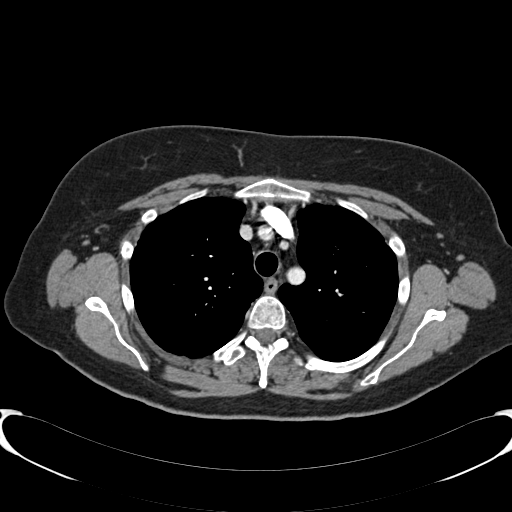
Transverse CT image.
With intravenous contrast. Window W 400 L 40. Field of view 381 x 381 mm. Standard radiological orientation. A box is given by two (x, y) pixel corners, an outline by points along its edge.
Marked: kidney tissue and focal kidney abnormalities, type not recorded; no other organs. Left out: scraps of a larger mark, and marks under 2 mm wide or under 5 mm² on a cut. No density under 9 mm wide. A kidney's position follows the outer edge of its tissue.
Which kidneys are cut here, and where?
No kidney is on this slice, which lies about 22 cm above the level of the kidneys.
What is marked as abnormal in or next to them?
None.